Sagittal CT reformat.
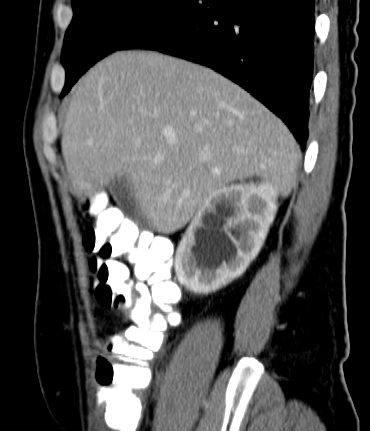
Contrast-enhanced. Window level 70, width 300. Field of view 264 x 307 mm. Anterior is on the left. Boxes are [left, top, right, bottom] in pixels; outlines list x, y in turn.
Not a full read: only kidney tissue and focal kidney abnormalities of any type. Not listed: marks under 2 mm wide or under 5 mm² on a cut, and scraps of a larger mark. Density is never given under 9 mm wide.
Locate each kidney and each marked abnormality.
The right renal parenchyma is at [173, 180, 279, 297].
No focal abnormality is marked in the right kidney on this image.